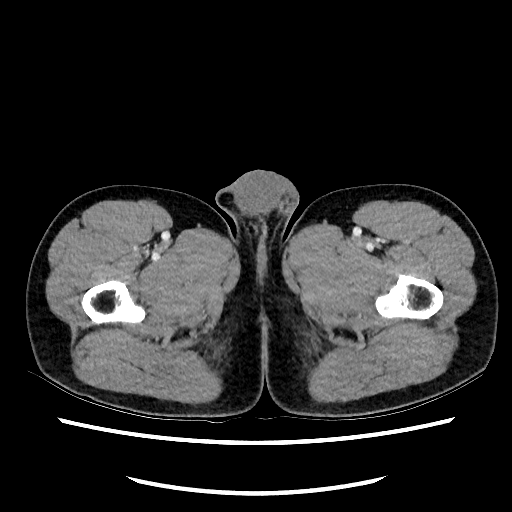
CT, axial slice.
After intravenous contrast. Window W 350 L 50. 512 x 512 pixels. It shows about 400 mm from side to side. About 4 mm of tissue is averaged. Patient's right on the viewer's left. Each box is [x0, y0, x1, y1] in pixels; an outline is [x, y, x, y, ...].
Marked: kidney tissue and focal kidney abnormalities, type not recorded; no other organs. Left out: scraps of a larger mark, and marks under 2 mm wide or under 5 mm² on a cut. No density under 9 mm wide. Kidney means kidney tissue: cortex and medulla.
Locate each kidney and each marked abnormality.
No kidney is on this slice, which lies about 26 cm below the level of the kidneys.